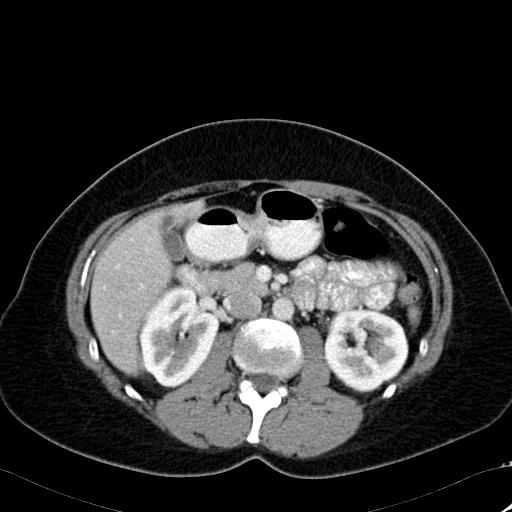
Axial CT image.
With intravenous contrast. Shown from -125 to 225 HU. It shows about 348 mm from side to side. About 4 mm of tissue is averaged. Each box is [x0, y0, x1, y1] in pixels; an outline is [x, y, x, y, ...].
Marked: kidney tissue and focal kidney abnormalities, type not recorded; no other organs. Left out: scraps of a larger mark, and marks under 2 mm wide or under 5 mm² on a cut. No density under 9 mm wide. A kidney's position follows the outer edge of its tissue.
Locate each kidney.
Right kidney tissue: outline [178, 287, 189, 288, 194, 291, 196, 295, 198, 312, 200, 314, 207, 313, 213, 315, 218, 321, 218, 330, 214, 337, 211, 349, 200, 368, 181, 385, 176, 387, 166, 387, 160, 384, 153, 375, 143, 368, 141, 359, 141, 331, 151, 309, 157, 301, 165, 293], at the level of its upper third. Left kidney tissue: outline [352, 310, 373, 311, 390, 317, 403, 329, 407, 338, 408, 357, 402, 368, 393, 378, 383, 382, 371, 391, 357, 391, 347, 385, 331, 368, 326, 357, 325, 343, 327, 341, 333, 320, 339, 314].
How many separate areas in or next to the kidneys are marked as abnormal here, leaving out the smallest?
None.
No focal lesion is recorded in either kidney on this cut.